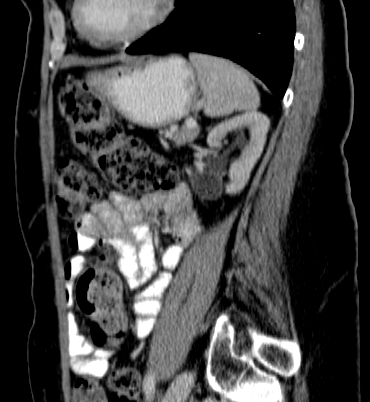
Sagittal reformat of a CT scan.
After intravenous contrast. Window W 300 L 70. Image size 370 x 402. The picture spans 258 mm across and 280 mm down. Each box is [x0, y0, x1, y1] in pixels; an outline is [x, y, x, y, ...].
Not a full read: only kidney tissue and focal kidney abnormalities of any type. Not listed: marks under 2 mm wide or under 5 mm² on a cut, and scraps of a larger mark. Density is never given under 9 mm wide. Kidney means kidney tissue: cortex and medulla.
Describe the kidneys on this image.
Left kidney tissue: [205, 108, 272, 197].
No focal abnormality is recorded in the left kidney on this cut.